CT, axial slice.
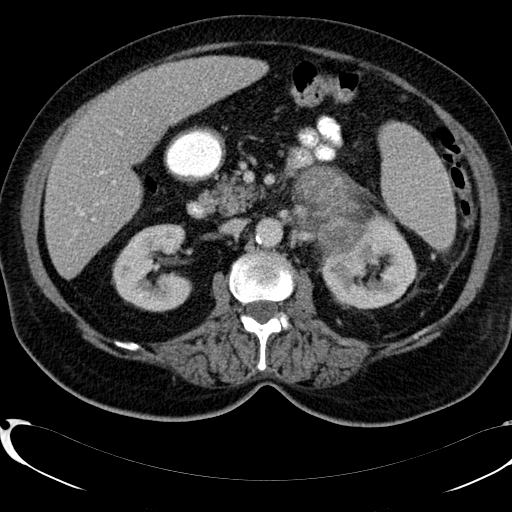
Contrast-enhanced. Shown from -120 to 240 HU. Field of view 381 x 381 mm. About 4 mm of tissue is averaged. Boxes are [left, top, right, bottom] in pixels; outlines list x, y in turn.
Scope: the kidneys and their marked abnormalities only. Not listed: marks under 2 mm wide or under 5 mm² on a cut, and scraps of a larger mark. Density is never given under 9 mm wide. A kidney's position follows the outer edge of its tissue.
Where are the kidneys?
The right renal parenchyma is at [111, 222, 194, 313], at the level of its middle third. Left kidney tissue: outline [372, 219, 382, 220, 385, 224, 394, 227, 402, 235, 404, 241, 407, 243, 407, 245, 410, 247, 411, 252, 413, 253, 415, 265, 417, 266, 417, 275, 415, 276, 413, 284, 407, 289, 399, 300, 393, 302, 392, 304, 381, 306, 380, 308, 359, 309, 355, 308, 354, 306, 344, 304, 331, 292, 331, 290, 325, 284, 321, 269, 333, 255, 352, 254, 353, 251, 356, 250, 359, 246, 361, 242, 361, 237, 366, 233, 368, 229, 368, 222].
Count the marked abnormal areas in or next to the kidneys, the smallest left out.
One.
Mass next to the left kidney, 66 x 39 mm, outline [314, 168, 330, 168, 342, 174, 352, 187, 357, 198, 357, 202, 360, 208, 360, 218, 362, 221, 361, 234, 357, 239, 355, 245, 347, 251, 332, 254, 324, 254, 320, 251, 319, 207, 317, 204, 307, 198, 301, 189, 302, 179, 308, 171]; more likely adrenal than renal; about 55 HU inside, lower than the kidney tissue beside it (about 100 HU).
No focal abnormality is marked in the right kidney on this image.